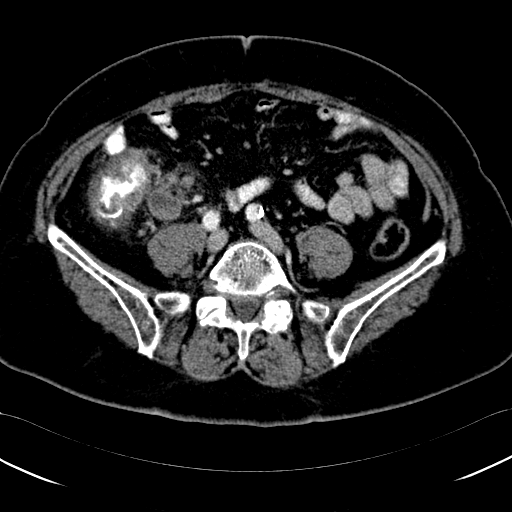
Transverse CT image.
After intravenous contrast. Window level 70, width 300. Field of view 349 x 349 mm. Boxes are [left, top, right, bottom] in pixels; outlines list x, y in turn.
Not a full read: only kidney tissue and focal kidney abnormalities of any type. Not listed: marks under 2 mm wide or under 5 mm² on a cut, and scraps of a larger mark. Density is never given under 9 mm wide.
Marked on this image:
The slice lies below the level of the kidneys, by roughly 4 cm; no kidney tissue is cut.